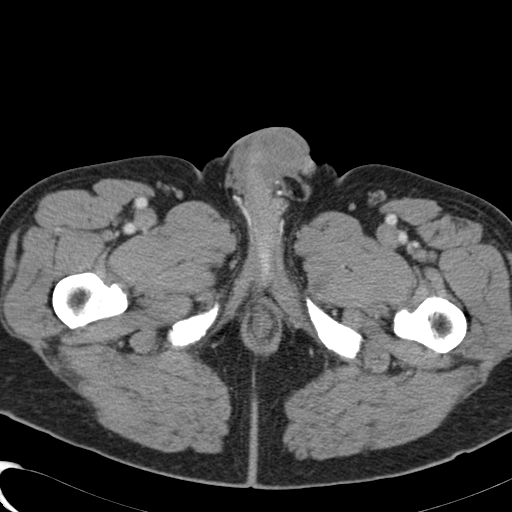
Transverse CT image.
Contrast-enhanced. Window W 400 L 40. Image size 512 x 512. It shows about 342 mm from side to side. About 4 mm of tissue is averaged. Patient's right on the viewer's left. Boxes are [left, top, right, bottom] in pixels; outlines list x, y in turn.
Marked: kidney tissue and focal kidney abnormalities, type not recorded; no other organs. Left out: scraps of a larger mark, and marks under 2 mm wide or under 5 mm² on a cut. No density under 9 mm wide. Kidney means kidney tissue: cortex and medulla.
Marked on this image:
No kidney is on this slice, which lies about 22 cm below the level of the kidneys.